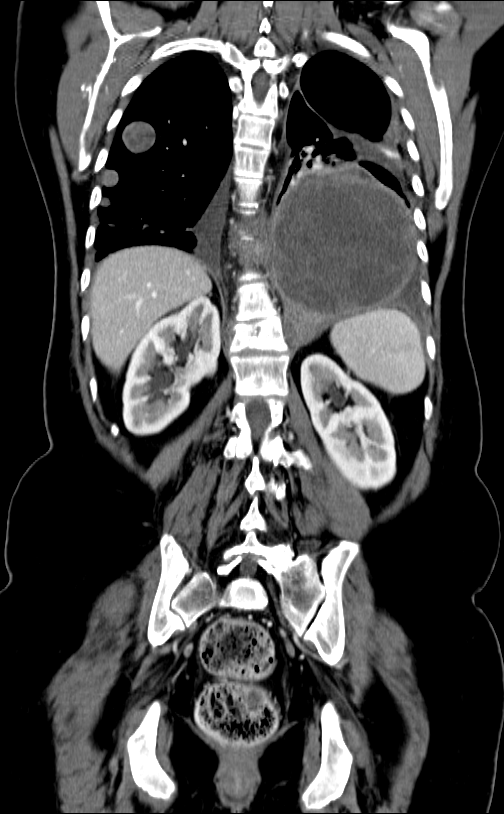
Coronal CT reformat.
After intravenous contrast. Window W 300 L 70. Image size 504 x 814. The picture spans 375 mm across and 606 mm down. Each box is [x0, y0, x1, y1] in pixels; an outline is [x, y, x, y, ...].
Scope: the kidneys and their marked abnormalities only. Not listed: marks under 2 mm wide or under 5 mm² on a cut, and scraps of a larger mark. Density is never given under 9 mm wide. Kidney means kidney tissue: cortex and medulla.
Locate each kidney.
Right kidney tissue: outline [199, 297, 207, 297, 217, 308, 219, 315, 221, 349, 218, 358, 217, 369, 211, 376, 206, 376, 201, 381, 193, 384, 190, 387, 190, 403, 188, 407, 163, 431, 153, 435, 134, 435, 128, 431, 124, 421, 123, 386, 126, 381, 129, 366, 138, 343, 156, 323, 178, 312]. Left kidney tissue: outline [314, 353, 321, 353, 332, 359, 344, 370, 353, 381, 358, 381, 361, 383, 374, 395, 382, 407, 392, 430, 396, 460, 395, 474, 393, 478, 384, 486, 371, 488, 367, 490, 357, 487, 332, 460, 324, 447, 315, 429, 301, 387, 300, 370, 302, 362, 309, 355].
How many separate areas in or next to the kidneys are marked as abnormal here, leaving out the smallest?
None.
No focal abnormality is marked in either kidney on this image.